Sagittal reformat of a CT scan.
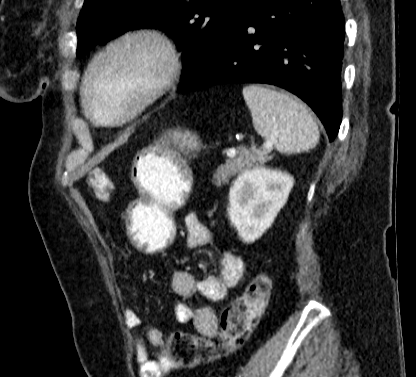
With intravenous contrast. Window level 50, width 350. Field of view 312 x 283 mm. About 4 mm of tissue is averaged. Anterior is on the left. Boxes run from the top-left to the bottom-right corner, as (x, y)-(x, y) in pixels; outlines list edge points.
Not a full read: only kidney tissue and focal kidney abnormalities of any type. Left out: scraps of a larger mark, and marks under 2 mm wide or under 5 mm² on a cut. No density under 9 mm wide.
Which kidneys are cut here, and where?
Left kidney (226, 165)-(296, 245).
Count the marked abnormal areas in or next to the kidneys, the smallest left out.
None.
No focal lesion is recorded in the left kidney on this cut.